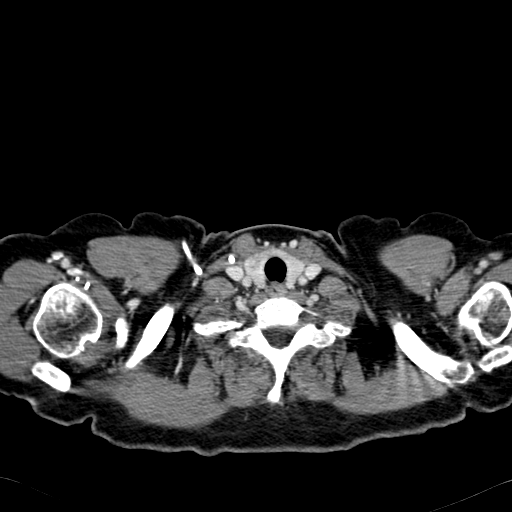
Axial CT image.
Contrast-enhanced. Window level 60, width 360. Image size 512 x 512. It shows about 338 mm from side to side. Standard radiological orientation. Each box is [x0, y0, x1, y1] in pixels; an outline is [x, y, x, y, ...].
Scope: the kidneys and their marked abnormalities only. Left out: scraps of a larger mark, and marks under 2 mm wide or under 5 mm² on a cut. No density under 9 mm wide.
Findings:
No kidney is on this slice, which lies roughly 24 cm above the level of the kidneys.